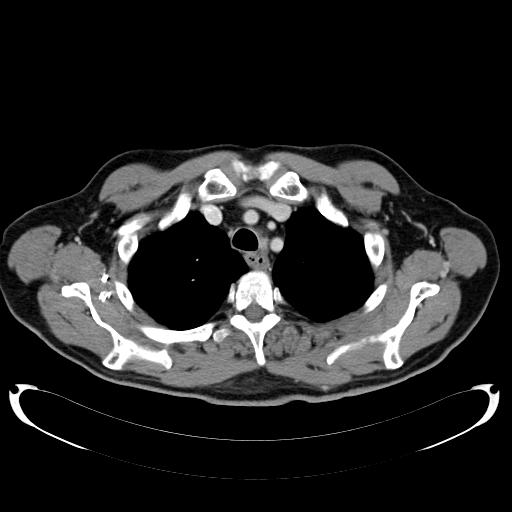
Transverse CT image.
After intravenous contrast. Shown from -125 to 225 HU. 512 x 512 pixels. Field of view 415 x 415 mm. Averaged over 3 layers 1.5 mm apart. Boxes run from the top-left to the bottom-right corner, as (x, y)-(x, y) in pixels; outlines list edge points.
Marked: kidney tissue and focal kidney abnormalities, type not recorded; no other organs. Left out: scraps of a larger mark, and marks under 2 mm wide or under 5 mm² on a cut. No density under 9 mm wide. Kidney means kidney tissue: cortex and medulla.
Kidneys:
No kidney is on this slice, which lies about 21 cm above the level of the kidneys.